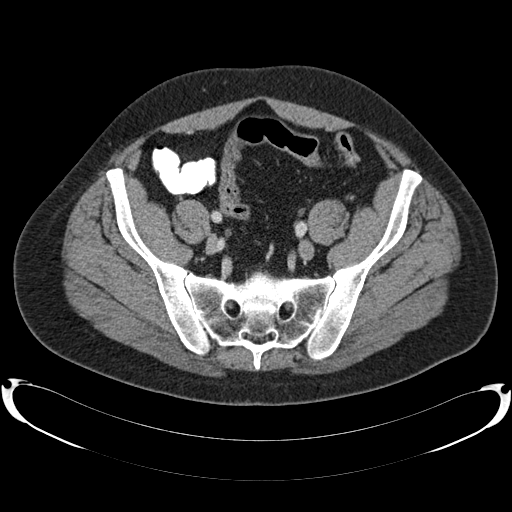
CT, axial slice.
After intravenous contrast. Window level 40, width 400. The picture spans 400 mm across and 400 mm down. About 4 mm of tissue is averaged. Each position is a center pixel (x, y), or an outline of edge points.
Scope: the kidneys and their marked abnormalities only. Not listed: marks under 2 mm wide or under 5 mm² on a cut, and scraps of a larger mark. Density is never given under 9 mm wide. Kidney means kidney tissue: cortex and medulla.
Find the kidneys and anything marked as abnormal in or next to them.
This slice is roughly 11 cm below the level of the kidneys and shows no kidney.